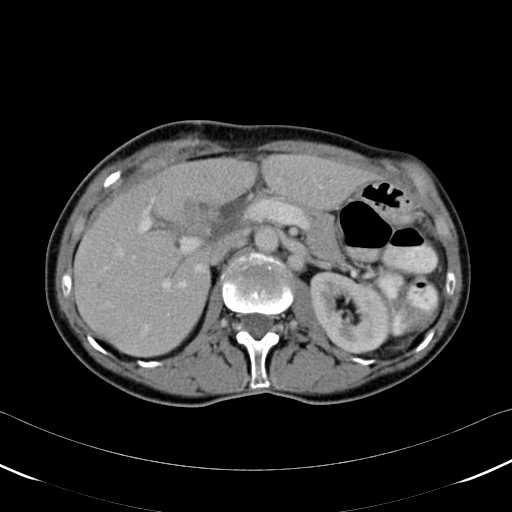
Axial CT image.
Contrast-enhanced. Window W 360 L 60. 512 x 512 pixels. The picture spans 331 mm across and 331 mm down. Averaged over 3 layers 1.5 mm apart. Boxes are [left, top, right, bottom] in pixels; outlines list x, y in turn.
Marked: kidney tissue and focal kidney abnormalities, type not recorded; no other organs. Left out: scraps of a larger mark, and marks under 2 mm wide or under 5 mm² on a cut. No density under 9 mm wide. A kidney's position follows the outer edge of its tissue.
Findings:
The right kidney is not seen on this cut. Left kidney [308, 270, 391, 355].
The left kidney shows no marked focal abnormality here.